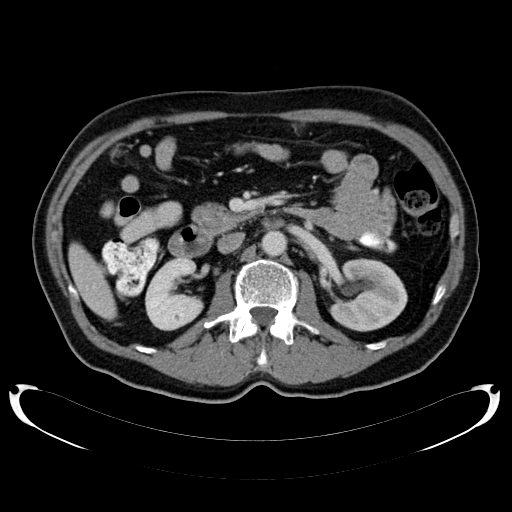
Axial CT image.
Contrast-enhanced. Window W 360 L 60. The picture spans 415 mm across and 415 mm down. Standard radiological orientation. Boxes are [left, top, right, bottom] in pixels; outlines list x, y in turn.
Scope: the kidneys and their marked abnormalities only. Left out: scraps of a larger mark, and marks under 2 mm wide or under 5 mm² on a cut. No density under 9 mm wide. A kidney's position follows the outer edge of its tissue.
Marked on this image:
Right kidney [143, 256, 204, 333], cut through its middle third. Left kidney tissue: [327, 257, 410, 334]; the slice crosses its middle third.
| Finding | Site and notes | Size | Density | Location |
|---|---|---|---|---|
| lesion, right kidney | smaller than 5 mm in this plane | - | - | [173, 314, 180, 321] |